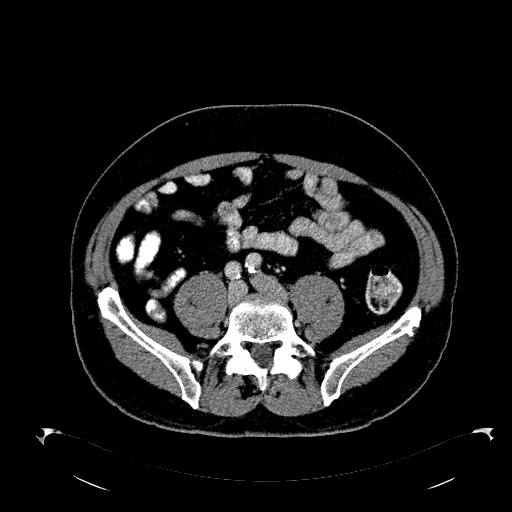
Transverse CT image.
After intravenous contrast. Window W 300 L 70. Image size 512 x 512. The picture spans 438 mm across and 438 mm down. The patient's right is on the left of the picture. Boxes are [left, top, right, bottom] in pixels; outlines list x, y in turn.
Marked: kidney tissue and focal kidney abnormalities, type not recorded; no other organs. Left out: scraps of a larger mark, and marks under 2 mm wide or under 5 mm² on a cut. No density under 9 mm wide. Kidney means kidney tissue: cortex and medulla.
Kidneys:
The slice lies below the level of the kidneys, by roughly 4 cm; no kidney tissue is cut.